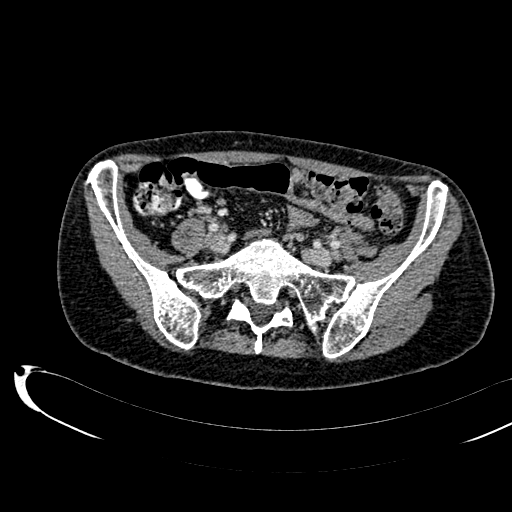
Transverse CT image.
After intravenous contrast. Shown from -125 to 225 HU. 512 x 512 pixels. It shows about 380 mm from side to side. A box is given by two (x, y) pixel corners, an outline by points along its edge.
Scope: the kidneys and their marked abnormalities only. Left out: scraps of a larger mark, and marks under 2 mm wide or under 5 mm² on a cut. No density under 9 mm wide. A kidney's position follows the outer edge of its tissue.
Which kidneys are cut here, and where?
No kidney is on this slice, which lies roughly 9 cm below the level of the kidneys.
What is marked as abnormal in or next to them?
None.